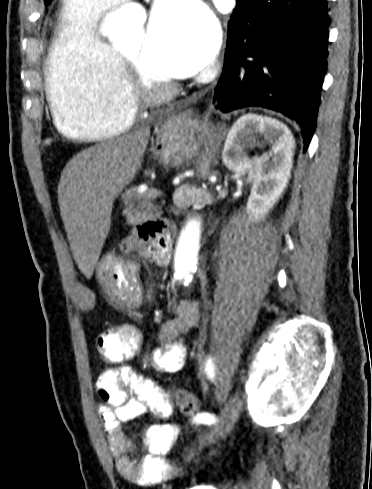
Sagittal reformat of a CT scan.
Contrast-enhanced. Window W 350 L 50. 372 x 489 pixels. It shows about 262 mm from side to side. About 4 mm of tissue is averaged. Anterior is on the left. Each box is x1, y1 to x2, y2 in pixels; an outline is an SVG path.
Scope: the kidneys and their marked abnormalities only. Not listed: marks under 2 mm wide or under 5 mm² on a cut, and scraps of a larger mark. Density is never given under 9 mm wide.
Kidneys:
The left renal parenchyma is at x1=221 y1=112 x2=296 y2=219.
No focal lesion is recorded in the left kidney on this cut.